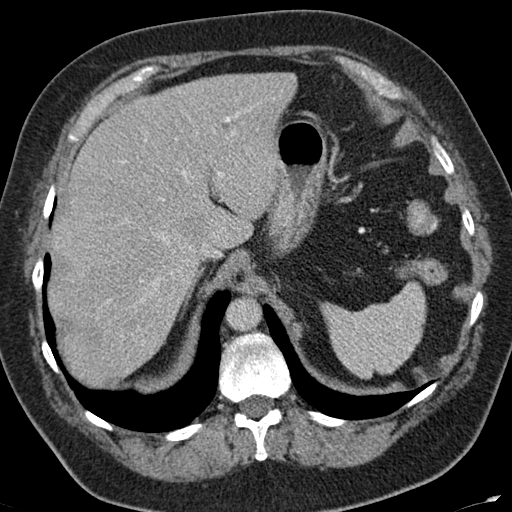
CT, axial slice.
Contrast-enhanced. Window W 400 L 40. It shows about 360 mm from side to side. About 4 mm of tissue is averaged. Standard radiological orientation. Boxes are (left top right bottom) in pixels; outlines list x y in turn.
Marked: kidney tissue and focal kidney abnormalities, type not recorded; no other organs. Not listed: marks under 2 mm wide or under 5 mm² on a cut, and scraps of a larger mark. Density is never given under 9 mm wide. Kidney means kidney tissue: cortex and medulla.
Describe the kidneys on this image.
No kidney is on this slice, which lies less than 3 cm above the level of the kidneys.